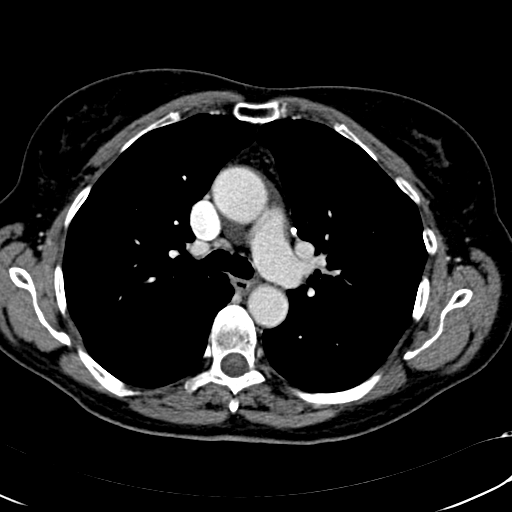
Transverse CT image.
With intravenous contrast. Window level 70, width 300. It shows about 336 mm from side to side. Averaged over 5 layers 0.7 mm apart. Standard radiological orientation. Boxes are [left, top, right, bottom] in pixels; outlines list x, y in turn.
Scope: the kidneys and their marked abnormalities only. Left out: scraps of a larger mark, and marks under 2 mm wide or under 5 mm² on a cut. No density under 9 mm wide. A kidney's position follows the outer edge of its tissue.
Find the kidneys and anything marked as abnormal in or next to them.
No kidney is on this slice, which lies roughly 16 cm above the level of the kidneys.